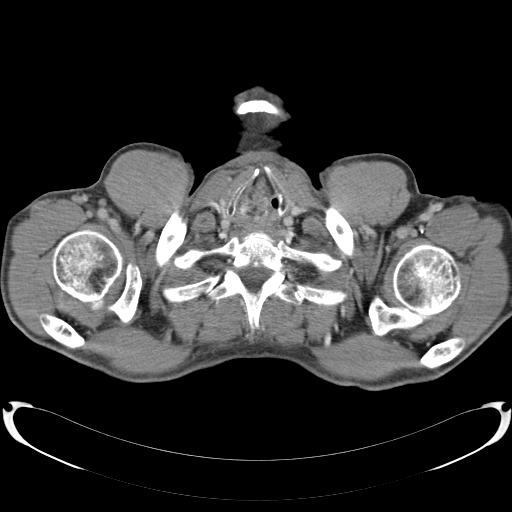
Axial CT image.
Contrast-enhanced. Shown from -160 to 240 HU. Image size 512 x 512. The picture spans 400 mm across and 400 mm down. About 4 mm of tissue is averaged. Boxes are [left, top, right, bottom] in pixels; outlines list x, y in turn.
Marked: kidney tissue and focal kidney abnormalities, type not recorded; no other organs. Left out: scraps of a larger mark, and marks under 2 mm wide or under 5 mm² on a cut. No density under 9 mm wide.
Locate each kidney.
No kidney is on this slice, which lies roughly 22 cm above the level of the kidneys.
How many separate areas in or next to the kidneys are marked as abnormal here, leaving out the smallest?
None.